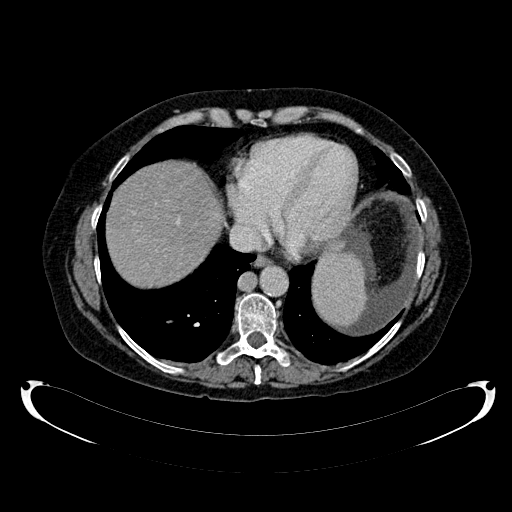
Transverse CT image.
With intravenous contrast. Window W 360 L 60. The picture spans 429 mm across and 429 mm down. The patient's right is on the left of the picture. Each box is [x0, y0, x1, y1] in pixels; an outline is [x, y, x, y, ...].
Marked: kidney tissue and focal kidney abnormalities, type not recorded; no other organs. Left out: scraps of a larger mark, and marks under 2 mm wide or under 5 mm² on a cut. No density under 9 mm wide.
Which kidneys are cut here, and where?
No kidney is on this slice, which lies about 6 cm above the level of the kidney.
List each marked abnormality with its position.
None.